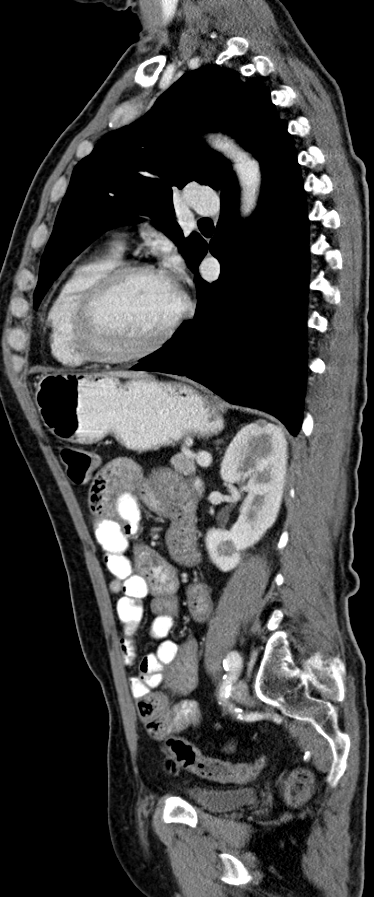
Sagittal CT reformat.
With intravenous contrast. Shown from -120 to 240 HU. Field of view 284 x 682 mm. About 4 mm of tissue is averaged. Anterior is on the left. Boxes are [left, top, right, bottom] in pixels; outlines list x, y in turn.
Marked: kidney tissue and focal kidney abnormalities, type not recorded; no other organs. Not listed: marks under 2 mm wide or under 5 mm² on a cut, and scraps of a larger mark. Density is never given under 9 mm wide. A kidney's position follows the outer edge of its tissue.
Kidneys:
The left renal parenchyma is at [204, 419, 289, 573].
[{"finding": "focal abnormality", "kidney": "left", "site": "lower pole", "size": "16 mm", "density": "attenuation near 70 HU, hypodense to the adjacent parenchyma (165 HU)", "location": "[215, 539, 238, 558]"},
{"finding": "focal abnormality", "kidney": "left", "site": "upper pole", "size": "7 mm", "location": "[256, 419, 267, 429]"}]